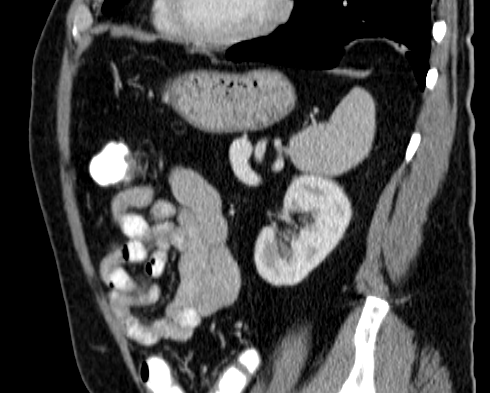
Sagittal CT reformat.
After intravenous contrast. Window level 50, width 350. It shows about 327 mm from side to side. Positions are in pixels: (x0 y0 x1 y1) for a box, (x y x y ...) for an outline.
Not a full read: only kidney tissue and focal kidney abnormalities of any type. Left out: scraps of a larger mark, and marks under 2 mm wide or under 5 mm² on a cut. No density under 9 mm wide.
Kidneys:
Left kidney tissue: outline (303 175 316 176 336 183 342 189 349 202 352 209 351 217 344 234 335 247 335 249 328 254 326 258 317 267 297 285 277 287 263 280 258 273 254 260 255 245 260 233 270 226 275 227 280 241 287 246 289 245 290 235 299 232 300 227 306 221 303 219 304 217 300 215 287 215 285 211 284 201 287 190 291 183 296 178).